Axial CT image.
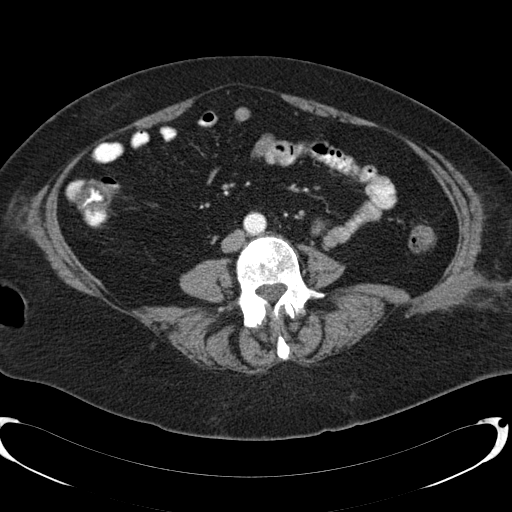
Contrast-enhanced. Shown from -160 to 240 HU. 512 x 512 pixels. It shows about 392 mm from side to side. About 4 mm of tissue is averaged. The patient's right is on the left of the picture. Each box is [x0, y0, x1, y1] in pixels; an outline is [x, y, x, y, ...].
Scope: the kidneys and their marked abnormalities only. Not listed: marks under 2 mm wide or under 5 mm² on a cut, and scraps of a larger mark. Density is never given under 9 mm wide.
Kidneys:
The slice lies below the level of the kidneys, by less than 3 cm; no kidney tissue is cut.